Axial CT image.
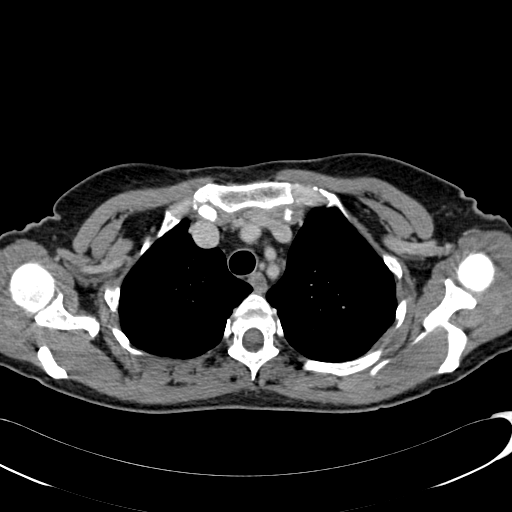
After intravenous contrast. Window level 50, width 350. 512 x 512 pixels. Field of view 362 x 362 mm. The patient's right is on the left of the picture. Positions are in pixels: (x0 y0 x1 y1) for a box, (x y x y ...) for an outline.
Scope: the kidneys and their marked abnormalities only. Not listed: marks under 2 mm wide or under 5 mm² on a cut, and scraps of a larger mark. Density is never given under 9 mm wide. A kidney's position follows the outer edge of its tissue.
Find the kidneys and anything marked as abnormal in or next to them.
The slice lies above the level of the kidneys, by roughly 18 cm; no kidney tissue is cut.